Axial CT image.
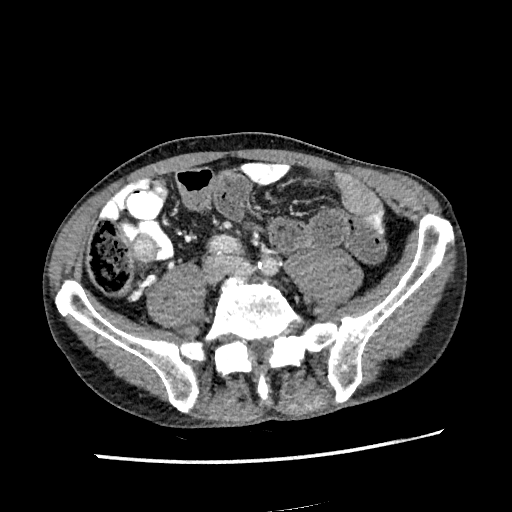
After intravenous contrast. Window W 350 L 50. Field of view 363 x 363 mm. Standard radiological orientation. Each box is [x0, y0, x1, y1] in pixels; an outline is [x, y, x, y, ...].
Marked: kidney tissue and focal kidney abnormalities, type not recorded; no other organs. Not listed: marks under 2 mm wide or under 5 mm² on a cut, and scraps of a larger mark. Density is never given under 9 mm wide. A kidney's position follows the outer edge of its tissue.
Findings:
No kidney is on this slice, which lies about 3 cm below the level of the kidneys.